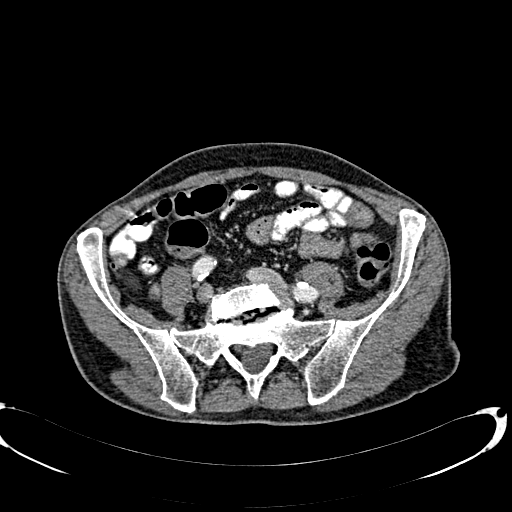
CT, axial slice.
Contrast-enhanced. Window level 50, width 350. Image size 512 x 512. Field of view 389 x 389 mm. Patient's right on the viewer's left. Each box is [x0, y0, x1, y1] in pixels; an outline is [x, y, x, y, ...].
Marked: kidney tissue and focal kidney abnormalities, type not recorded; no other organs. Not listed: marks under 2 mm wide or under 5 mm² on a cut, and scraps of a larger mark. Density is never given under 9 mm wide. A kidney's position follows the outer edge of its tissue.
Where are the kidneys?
This slice is roughly 7 cm below the level of the kidney and shows no kidney.
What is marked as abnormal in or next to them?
None.